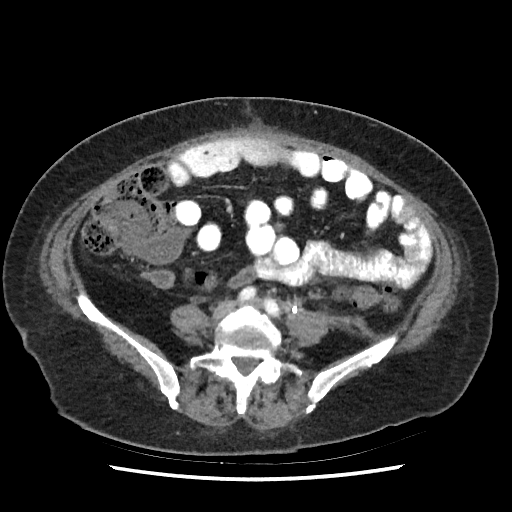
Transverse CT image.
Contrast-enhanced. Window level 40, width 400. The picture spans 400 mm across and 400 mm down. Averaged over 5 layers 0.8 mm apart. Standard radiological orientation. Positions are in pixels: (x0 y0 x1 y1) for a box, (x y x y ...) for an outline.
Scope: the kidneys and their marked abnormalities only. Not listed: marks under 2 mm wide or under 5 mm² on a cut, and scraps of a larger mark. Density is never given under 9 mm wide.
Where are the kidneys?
The slice lies below the level of the kidneys, by roughly 3 cm; no kidney tissue is cut.
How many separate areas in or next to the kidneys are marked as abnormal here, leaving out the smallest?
None.